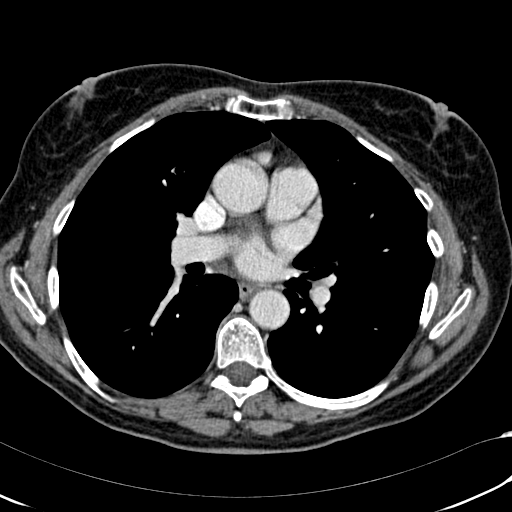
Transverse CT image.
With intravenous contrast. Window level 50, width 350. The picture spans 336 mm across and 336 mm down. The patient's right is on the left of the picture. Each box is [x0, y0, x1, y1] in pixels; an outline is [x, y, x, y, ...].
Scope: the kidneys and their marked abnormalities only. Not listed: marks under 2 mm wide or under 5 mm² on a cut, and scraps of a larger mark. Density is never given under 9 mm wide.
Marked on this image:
The slice lies above the level of the kidneys, by roughly 13 cm; no kidney tissue is cut.